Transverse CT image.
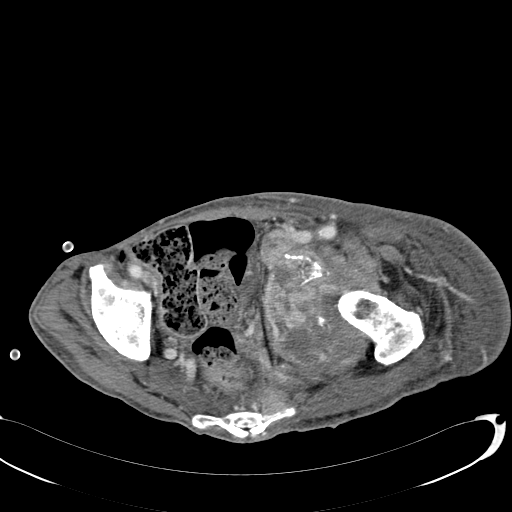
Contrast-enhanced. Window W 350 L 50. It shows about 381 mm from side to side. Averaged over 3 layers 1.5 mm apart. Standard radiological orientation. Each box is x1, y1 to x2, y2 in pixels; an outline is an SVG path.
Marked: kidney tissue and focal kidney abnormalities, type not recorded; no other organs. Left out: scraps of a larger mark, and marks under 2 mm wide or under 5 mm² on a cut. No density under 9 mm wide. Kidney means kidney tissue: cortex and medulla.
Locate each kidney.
No kidney is on this slice, which lies about 9 cm below the level of the kidney.
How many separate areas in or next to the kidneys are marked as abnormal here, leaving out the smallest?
None.